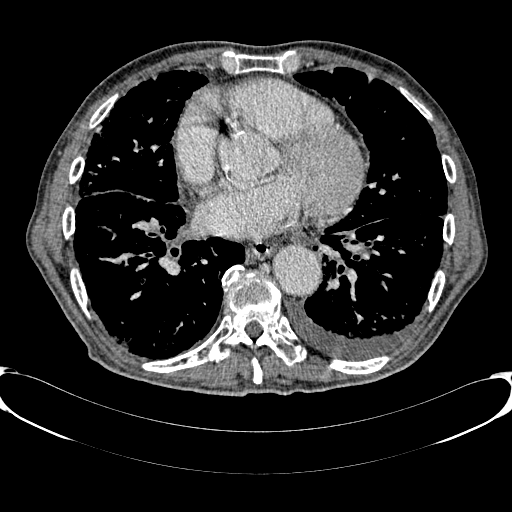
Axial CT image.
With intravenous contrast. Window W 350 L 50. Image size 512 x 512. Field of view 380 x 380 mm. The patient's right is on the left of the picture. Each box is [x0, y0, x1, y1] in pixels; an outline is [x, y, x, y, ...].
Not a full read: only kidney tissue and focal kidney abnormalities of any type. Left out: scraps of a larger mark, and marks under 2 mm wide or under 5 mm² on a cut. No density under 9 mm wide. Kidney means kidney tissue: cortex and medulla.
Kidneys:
No kidney is on this slice, which lies about 9 cm above the level of the kidneys.